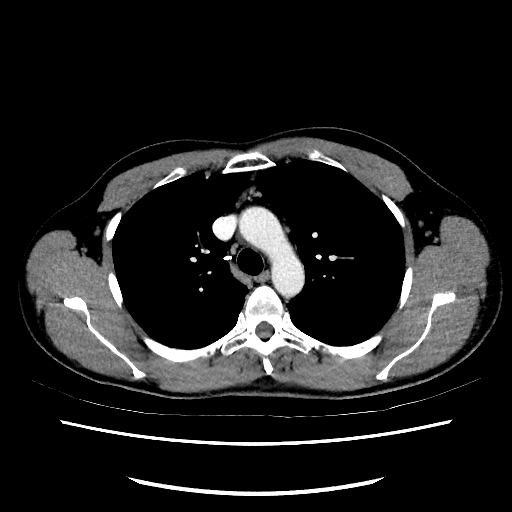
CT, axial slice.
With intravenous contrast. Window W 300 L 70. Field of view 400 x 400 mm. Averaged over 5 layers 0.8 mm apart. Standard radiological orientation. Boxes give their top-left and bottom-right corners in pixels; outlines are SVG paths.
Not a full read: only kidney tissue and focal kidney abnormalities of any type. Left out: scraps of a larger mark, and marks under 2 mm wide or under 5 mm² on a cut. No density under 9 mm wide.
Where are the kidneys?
The slice lies above the level of the kidneys, by roughly 21 cm; no kidney tissue is cut.
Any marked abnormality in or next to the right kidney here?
No.
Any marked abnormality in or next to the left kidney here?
No.